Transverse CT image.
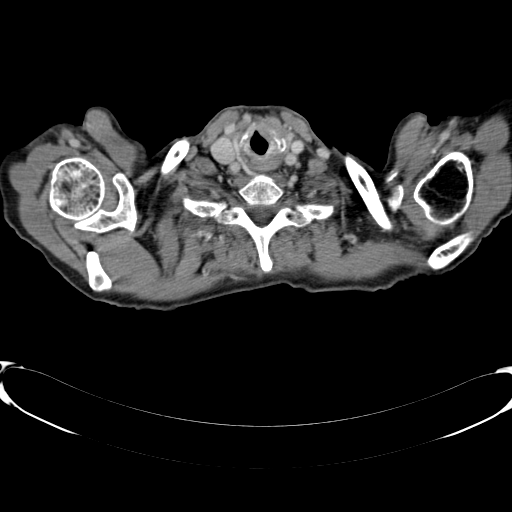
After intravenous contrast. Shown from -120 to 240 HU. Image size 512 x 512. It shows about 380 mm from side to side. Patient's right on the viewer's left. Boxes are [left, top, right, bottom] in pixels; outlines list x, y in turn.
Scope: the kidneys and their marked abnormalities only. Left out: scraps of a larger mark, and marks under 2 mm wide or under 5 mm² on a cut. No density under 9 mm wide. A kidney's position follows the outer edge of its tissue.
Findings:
The slice lies above the level of the kidneys, by about 23 cm; no kidney tissue is cut.